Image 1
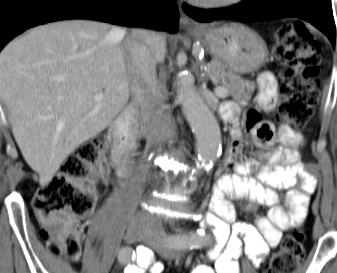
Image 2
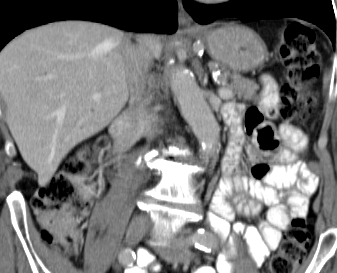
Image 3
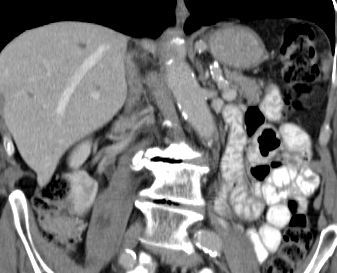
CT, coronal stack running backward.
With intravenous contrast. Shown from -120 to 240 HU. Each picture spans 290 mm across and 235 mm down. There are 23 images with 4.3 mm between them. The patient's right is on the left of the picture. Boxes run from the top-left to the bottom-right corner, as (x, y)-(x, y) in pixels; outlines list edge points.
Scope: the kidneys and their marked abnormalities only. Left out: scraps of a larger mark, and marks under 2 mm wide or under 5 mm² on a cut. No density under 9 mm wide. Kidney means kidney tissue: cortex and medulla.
The right kidney comes into view on image 2.
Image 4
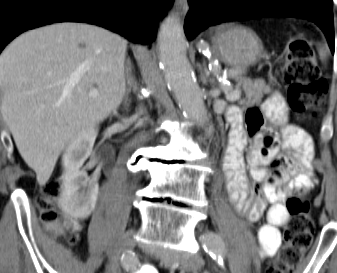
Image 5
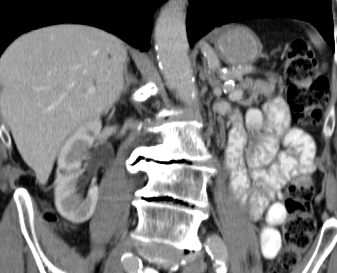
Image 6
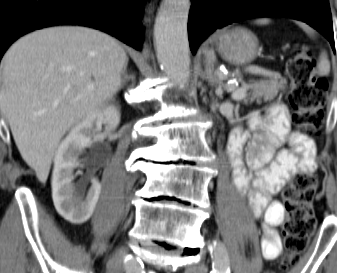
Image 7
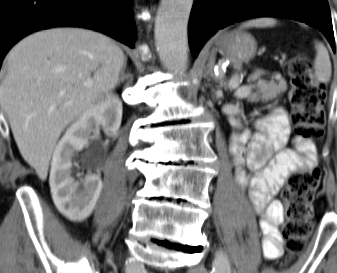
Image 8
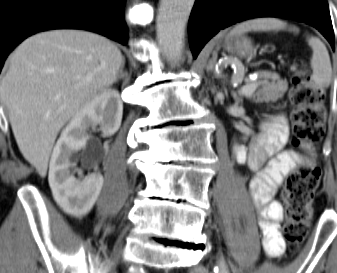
On image 7, right kidney (47, 94)-(124, 223). Focal lesion of the right kidney, anterolateral part, at the junction of the lower third and middle third, 0.7 x 0.4 cm, on image 5 at (58, 168)-(69, 174). The right kidney has a focal lesion of 0.6 x 0.5 cm, lateral lower third, seen on image 7, (64, 203)-(71, 209).
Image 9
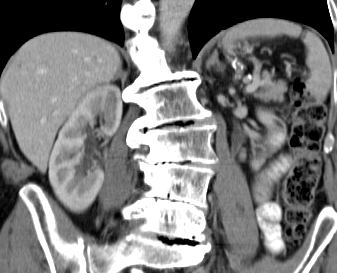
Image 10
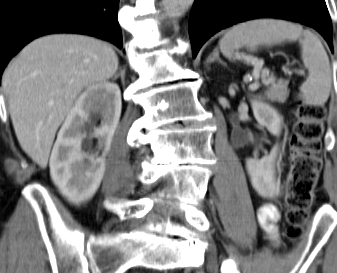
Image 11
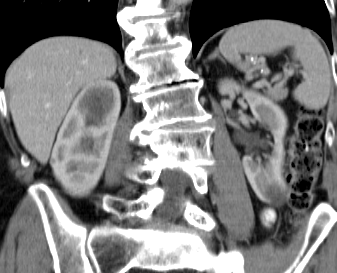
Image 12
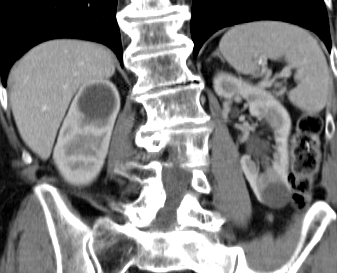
Left kidney: first seen on image 9. Image 12: right kidney (51, 76)-(122, 189) and left kidney outline (219, 72) (226, 72) (231, 75) (235, 75) (247, 82) (250, 82) (254, 85) (265, 89) (271, 93) (286, 108) (291, 120) (291, 131) (289, 135) (289, 152) (291, 162) (288, 173) (288, 181) (290, 183) (291, 190) (282, 184) (271, 184) (268, 185) (265, 189) (261, 200) (257, 200) (256, 195) (253, 192) (244, 174) (242, 168) (242, 157) (243, 155) (250, 155) (253, 161) (257, 163) (259, 170) (262, 172) (264, 170) (264, 167) (267, 167) (270, 164) (273, 157) (275, 150) (274, 135) (272, 129) (265, 121) (258, 120) (251, 115) (249, 110) (249, 104) (240, 94) (235, 94) (229, 98) (221, 98) (216, 94) (214, 90) (213, 80) (216, 74). The right kidney has a focal lesion of 0.6 x 0.5 cm, posterolateral part, at the junction of the lower third and middle third, seen from image 11 to 12; on image 11 it is at (49, 158)-(56, 164). A further focal lesion on the right goes on past image 12. The left kidney shows a focal lesion that goes on past image 12.
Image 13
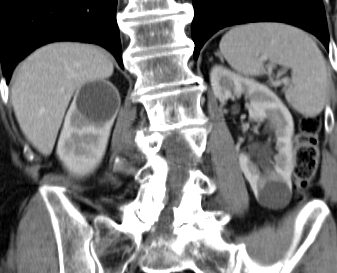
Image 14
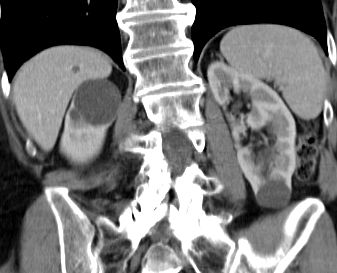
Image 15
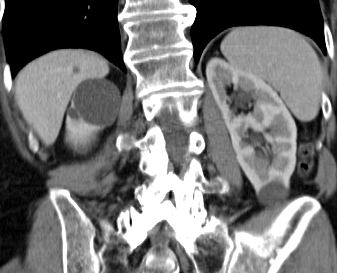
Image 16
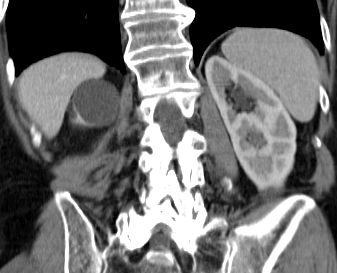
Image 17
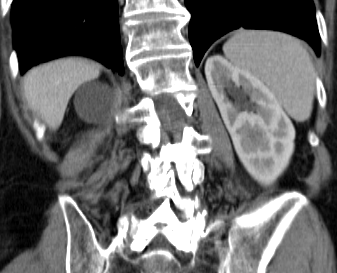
Image 16: right kidney (72, 110)-(98, 129) and left kidney (203, 52)-(298, 193). Focal lesion of the left kidney, lower third, 3.0 x 2.6 cm, seen from image 11 to 16; on image 13 it is at (256, 180)-(293, 212); attenuation near 10 HU, near water density. A focal lesion on the right continues beyond image 17. Right kidney: last seen on image 16.
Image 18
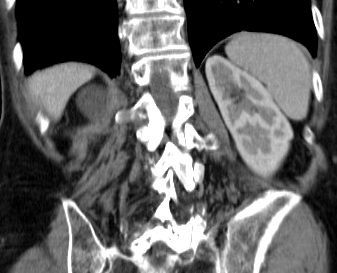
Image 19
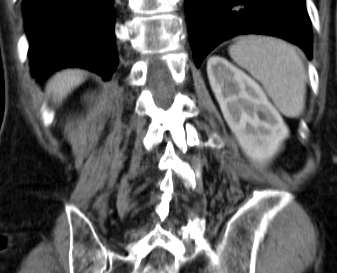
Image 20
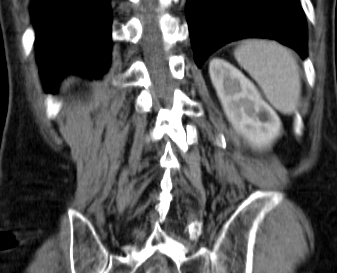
On image 19, left kidney (205, 53)-(290, 167). 4.9 x 4.4 cm focal lesion of the right kidney, posterior upper third, seen from image 10 to 19; on image 15 it is at outline (87, 78) (103, 78) (115, 84) (118, 88) (122, 100) (122, 108) (118, 116) (111, 124) (88, 124) (84, 122) (81, 116) (77, 121) (73, 120) (67, 114) (70, 107) (74, 107) (74, 104) (72, 101) (72, 94) (74, 90) (78, 84); mean about 5 HU, near water density, hypodense to the adjacent parenchyma (120 HU). The left kidney shows a focal lesion that goes on past image 20.
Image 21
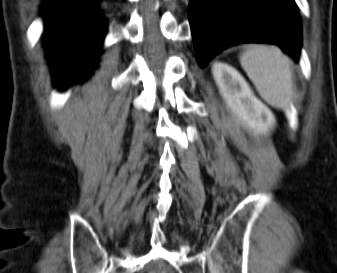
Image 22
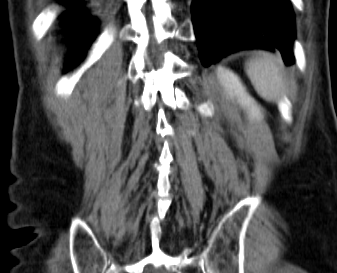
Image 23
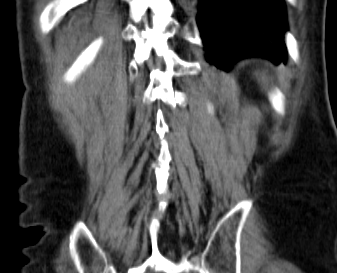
Image 22: left kidney (216, 66)-(265, 120). 1.2 x 1.0 cm focal lesion of the left kidney, posterior middle third, seen from image 19 to 21; on image 20 it is at (256, 109)-(269, 125); average density 10 HU, close to water in density, hypodense to the adjacent parenchyma (120 HU). The left kidney ends on image 22.
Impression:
Right kidney: about 13 cm long, about 140 mL of kidney tissue, four marked focal lesions seen on these images.
The left kidney measures about 13.5 cm from pole to pole (tissue volume about 170 mL), with two marked focal lesions.